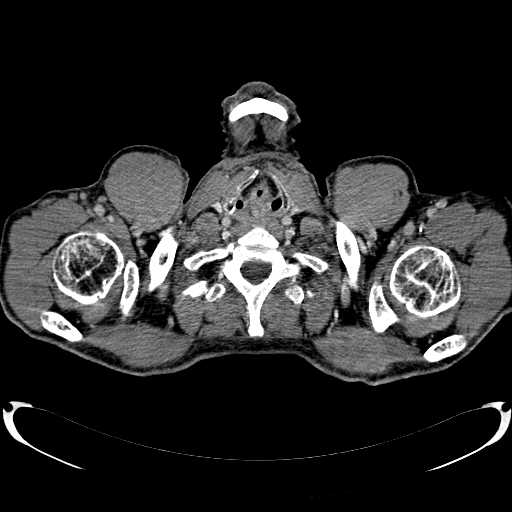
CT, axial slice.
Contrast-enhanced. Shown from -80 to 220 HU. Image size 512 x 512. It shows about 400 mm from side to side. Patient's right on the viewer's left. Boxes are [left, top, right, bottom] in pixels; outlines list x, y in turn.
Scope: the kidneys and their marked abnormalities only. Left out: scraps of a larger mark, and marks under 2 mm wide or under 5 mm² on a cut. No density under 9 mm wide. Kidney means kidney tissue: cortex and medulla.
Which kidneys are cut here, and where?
The slice lies above the level of the kidneys, by about 23 cm; no kidney tissue is cut.
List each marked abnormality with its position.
None.